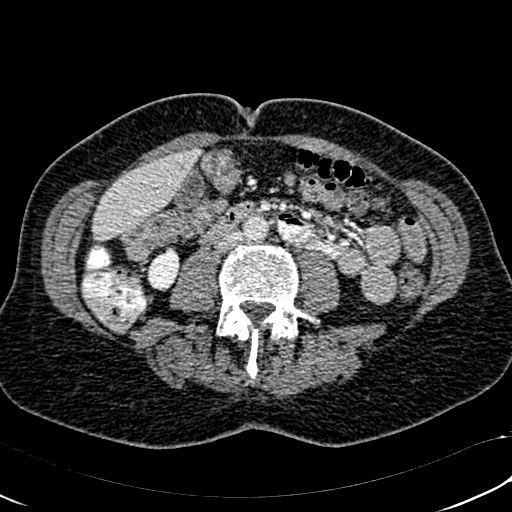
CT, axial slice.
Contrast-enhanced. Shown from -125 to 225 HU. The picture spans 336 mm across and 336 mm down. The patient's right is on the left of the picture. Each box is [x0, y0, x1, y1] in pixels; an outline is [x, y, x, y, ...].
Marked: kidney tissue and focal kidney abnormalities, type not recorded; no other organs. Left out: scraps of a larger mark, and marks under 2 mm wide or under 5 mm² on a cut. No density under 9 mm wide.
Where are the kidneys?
Right kidney tissue: [145, 248, 182, 292], cut through its lower pole. The left kidney ends at about this level.
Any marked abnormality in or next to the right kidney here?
No. No focal abnormality is recorded in the right kidney on this cut.
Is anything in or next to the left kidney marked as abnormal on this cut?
No.